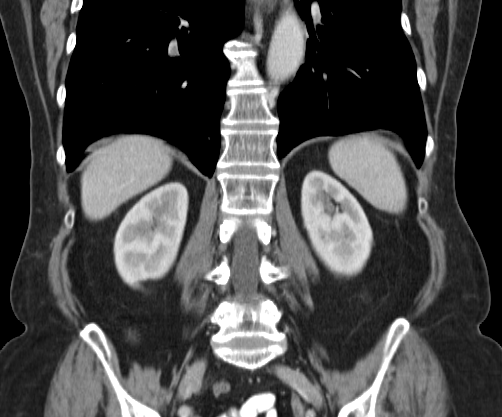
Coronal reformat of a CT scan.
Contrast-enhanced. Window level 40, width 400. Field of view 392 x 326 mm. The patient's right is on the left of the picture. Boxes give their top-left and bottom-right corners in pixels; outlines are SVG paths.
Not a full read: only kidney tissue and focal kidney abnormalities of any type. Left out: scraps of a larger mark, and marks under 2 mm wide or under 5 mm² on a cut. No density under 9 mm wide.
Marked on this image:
Right kidney tissue: outline M176 181L183 184L187 190L188 207L183 234L181 237L175 260L166 274L161 278H149L146 280H141L138 282L140 284L137 287L130 286L124 281V279L117 269L115 260L116 233L124 220L126 214L141 198L152 190L159 188L164 184Z. Left kidney tissue: outline M314 170L326 173L339 181L351 194H353L359 204L362 206L366 214L372 232L371 251L363 267L354 275H338L334 273L326 265L313 248L308 231L304 225L302 213V189L304 180L308 173Z.
| Finding and side | Description | Size on this cut | Attenuation | Position |
|---|---|---|---|---|
| focal abnormality, right kidney | - | - | - | x1=137 y1=277 x2=154 y2=283 |